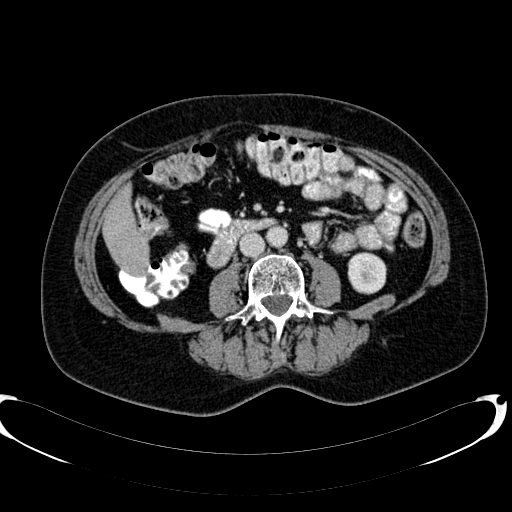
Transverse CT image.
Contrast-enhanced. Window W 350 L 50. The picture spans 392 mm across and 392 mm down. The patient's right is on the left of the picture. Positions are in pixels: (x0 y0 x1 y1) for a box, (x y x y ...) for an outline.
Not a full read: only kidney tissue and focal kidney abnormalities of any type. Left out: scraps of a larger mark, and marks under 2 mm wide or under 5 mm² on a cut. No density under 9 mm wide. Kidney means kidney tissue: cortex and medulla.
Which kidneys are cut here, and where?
No right kidney on this image. Left kidney tissue: (345 251 389 296), at the level of its lower third.
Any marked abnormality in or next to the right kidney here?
No.
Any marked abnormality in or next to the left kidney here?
No. The left kidney shows no marked lesion here.